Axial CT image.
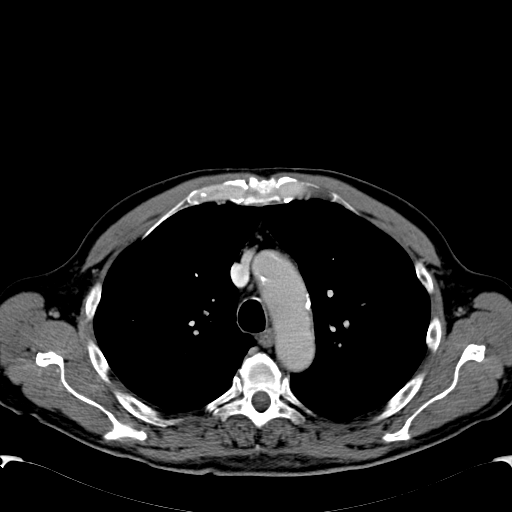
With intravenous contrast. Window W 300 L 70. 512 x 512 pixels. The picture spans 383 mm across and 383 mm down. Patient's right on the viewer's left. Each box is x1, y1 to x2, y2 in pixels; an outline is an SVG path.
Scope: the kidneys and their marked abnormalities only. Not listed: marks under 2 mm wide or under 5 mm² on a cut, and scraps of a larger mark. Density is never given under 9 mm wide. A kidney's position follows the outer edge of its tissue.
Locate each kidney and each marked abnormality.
This slice is about 18 cm above the level of the kidneys and shows no kidney.